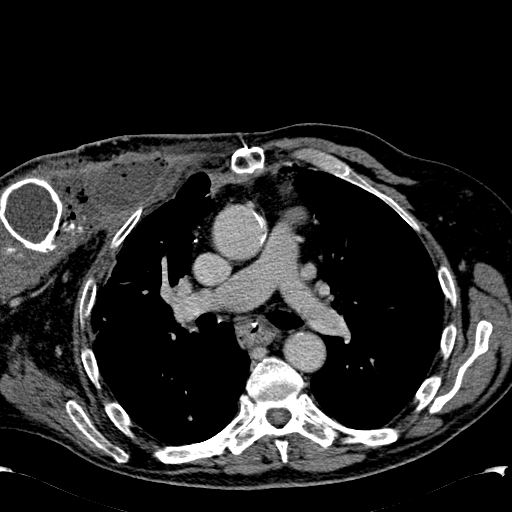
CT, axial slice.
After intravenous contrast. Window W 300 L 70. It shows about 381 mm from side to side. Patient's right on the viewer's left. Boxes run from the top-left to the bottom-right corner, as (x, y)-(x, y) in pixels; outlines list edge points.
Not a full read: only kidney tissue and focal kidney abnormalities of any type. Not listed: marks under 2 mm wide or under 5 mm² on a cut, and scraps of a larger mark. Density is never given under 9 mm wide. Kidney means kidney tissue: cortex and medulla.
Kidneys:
This slice is roughly 15 cm above the level of the kidneys and shows no kidney.